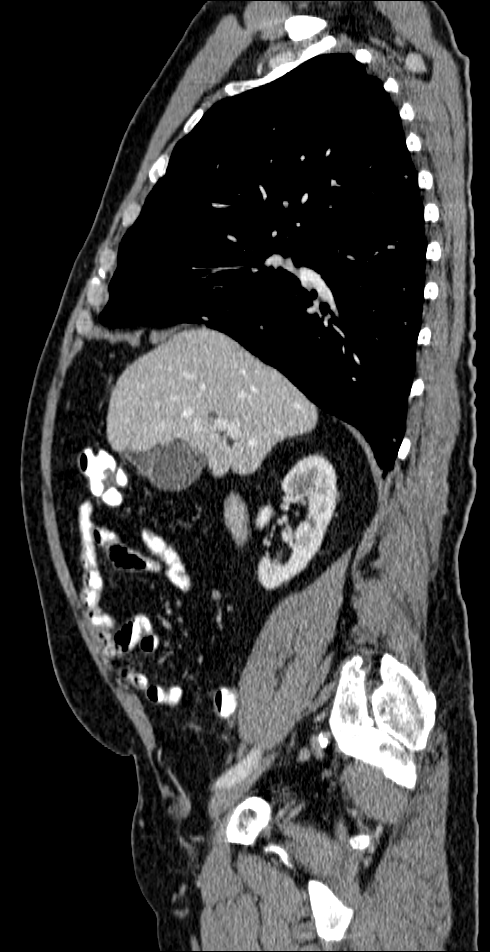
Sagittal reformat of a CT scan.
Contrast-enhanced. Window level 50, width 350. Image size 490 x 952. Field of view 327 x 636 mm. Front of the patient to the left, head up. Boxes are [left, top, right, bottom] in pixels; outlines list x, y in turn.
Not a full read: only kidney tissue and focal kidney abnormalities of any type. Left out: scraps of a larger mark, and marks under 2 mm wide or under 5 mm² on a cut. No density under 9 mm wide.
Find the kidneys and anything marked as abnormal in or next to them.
Right kidney tissue: in two parts, outline [309, 454, 324, 456, 332, 466, 333, 472, 335, 474, 336, 485, 335, 509, 333, 511, 332, 518, 326, 529, 324, 537, 320, 542, 317, 552, 312, 556, 312, 558, 305, 568, 294, 577, 290, 577, 287, 581, 283, 582, 280, 586, 267, 590, 261, 585, 258, 576, 258, 567, 261, 560, 268, 557, 274, 563, 278, 562, 280, 564, 285, 564, 290, 558, 291, 553, 293, 551, 294, 533, 296, 531, 296, 528, 308, 519, 308, 505, 301, 501, 295, 501, 291, 496, 287, 496, 282, 489, 282, 481, 288, 472, 293, 468, 294, 465] and [256, 504, 274, 527].
The right kidney shows no marked abnormality here.